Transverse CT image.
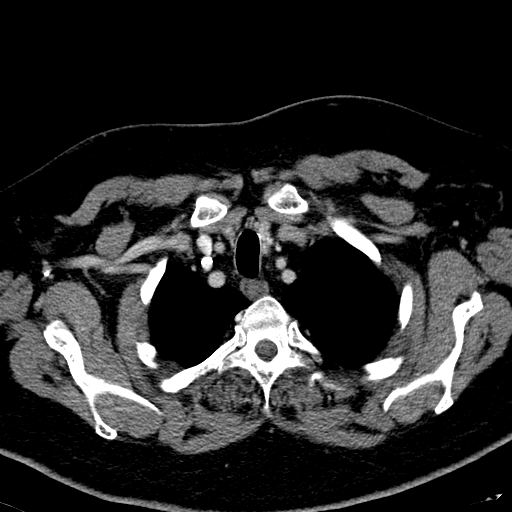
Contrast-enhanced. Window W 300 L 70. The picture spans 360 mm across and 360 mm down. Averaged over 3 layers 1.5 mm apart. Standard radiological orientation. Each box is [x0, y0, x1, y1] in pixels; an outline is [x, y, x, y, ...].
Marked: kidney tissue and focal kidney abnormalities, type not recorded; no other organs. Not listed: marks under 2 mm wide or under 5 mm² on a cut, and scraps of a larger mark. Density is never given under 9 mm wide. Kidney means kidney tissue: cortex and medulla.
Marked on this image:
No kidney is on this slice, which lies about 24 cm above the level of the kidneys.